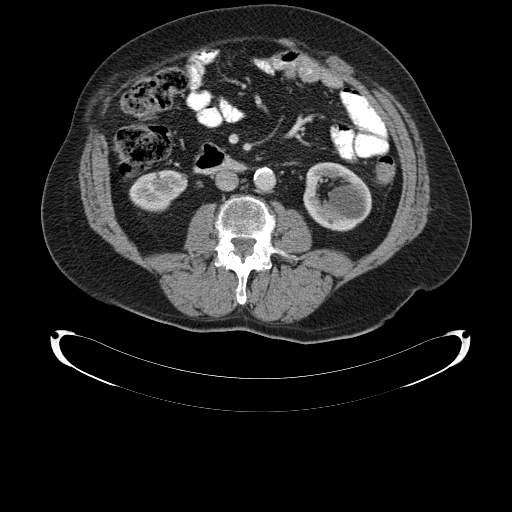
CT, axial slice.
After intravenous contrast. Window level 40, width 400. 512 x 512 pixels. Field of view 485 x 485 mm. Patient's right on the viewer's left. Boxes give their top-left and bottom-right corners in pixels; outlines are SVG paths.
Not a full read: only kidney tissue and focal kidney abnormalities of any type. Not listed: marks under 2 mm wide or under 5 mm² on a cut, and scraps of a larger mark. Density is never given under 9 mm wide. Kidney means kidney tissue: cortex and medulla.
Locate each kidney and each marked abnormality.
Right kidney tissue: x1=128 y1=168 x2=189 y2=213, cut through its lower third. Left kidney tissue: x1=302 y1=160 x2=375 y2=233.
| Finding | Site and notes | Size | Density | Location |
|---|---|---|---|---|
| focal abnormality, right kidney | anterior part | 6 x 3 mm | - | x1=154 y1=171 x2=160 y2=179 |
| focal abnormality, right kidney | anteromedial part | 7 x 6 mm | - | x1=180 y1=172 x2=189 y2=180 |
| focal abnormality, left kidney | posterior part | 8 x 6 mm | - | x1=326 y1=216 x2=335 y2=226 |
| focal abnormality, left kidney | lateral part | 39 x 33 mm | about 15 HU inside, hypodense to the adjacent parenchyma (100 HU) | x1=327 y1=184 x2=367 y2=221 |